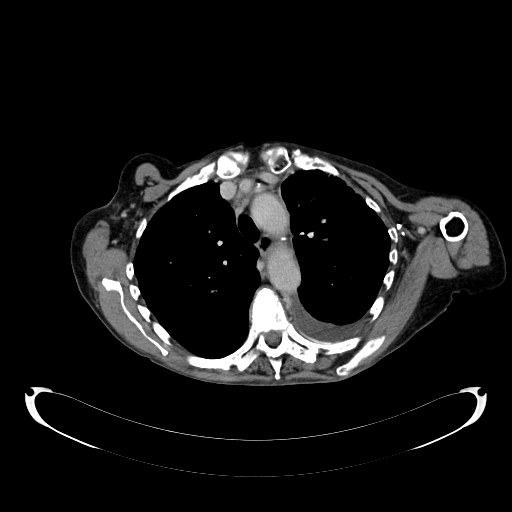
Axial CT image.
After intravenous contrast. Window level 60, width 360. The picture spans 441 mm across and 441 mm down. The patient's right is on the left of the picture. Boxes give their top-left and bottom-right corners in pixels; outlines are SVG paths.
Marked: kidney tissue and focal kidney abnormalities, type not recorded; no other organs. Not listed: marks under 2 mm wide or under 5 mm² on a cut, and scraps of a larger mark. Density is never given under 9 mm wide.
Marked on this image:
No kidney is on this slice, which lies about 15 cm above the level of the kidneys.